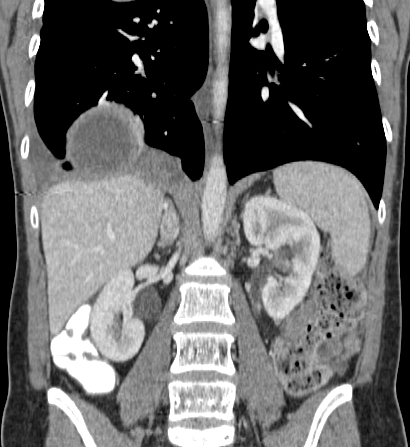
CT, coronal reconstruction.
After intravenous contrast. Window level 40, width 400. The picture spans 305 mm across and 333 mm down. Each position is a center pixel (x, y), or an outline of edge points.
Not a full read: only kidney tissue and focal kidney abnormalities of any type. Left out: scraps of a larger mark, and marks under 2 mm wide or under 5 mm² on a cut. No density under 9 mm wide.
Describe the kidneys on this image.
Right kidney tissue: outline (125, 270) (131, 270) (131, 273) (134, 277) (131, 290) (131, 293) (134, 295) (134, 298) (130, 306) (131, 308) (125, 308) (118, 312) (119, 317) (139, 319) (139, 321) (142, 323) (145, 329) (145, 338) (138, 351) (131, 359) (124, 361) (122, 363) (116, 363) (106, 357) (98, 349) (98, 346) (92, 335) (91, 321) (94, 311) (94, 305) (101, 297) (105, 286). Left kidney tissue: outline (253, 198) (277, 198) (277, 200) (283, 204) (295, 208) (305, 214) (308, 214) (320, 238) (316, 268) (313, 271) (309, 283) (309, 288) (296, 306) (283, 320) (280, 321) (273, 320) (267, 312) (267, 309) (263, 304) (263, 288) (264, 285) (271, 280) (276, 280) (282, 285) (290, 277) (291, 275) (283, 272) (276, 265) (286, 264) (288, 262) (284, 258) (281, 256) (275, 258) (271, 250) (267, 250) (262, 244) (261, 244) (259, 247) (254, 246) (247, 238) (244, 230) (244, 214) (247, 211) (248, 202).
Abnormality of the left kidney, 1.5 x 0.7 cm, at center (277, 260). Abnormality of the left kidney, lateral part, 3.6 x 1.9 cm, outline (303, 308) (313, 308) (317, 311) (323, 311) (310, 313) (309, 314) (311, 316) (305, 320) (307, 321) (307, 324) (303, 326) (306, 334) (300, 335) (296, 338) (297, 340) (295, 341) (286, 341) (282, 338) (284, 335) (284, 334) (281, 329) (283, 327) (282, 325) (284, 323) (284, 321) (287, 317) (292, 315) (289, 313) (295, 310) (300, 310); attenuation near 55 HU, lower than the kidney tissue beside it (about 165 HU).
The right kidney shows no marked abnormality here.
Summary: two separate marked areas; the largest, on the left, measures 3.6 x 1.9 cm.